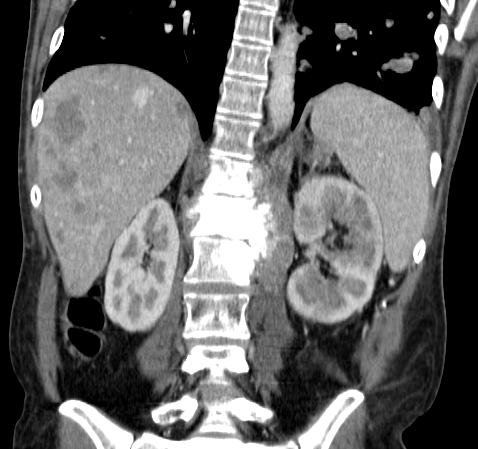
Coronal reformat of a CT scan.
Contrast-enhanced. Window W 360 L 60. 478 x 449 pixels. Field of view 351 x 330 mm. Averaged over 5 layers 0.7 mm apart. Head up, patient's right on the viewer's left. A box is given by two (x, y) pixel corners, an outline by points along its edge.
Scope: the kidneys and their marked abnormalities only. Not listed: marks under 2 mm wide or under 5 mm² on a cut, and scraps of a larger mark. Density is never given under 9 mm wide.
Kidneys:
Right kidney tissue: (102, 196)-(181, 333). Left kidney tissue: (285, 176)-(385, 325).
The right kidney shows no marked lesion here.